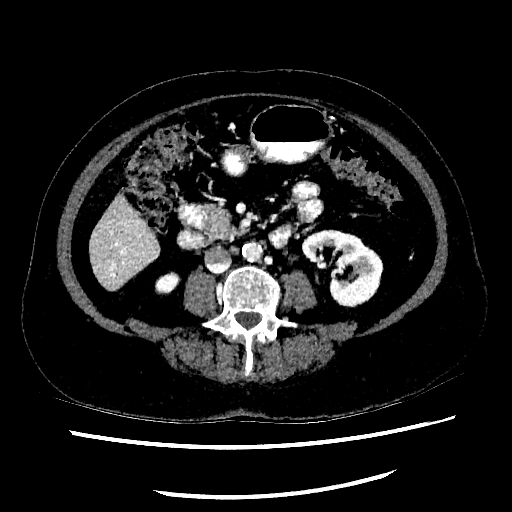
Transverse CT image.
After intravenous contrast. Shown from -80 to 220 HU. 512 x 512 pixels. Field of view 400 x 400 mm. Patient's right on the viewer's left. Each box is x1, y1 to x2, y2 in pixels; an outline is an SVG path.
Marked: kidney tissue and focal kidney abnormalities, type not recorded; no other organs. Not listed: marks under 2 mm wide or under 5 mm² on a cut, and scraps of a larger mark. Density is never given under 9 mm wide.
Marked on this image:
Right kidney tissue: x1=154 y1=272 x2=182 y2=297, at the level of its lower pole. The left renal parenchyma is at x1=300 y1=228 x2=385 y2=307.
No focal abnormality is marked in either kidney on this image.